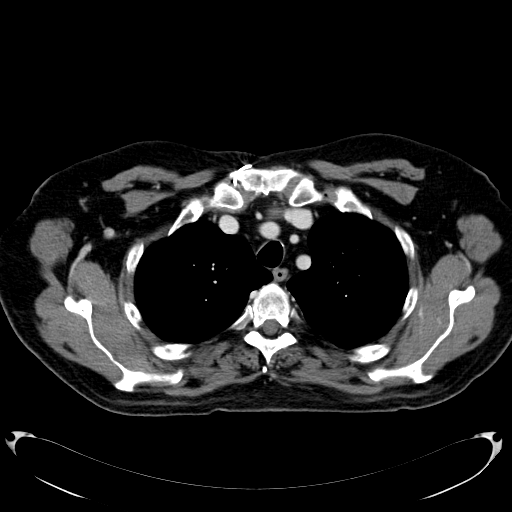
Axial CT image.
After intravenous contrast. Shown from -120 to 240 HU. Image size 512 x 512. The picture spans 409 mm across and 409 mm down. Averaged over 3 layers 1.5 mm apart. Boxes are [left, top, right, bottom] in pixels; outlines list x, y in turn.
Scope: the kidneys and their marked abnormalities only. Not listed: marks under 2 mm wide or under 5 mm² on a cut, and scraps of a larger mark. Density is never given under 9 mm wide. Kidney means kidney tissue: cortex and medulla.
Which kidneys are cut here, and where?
This slice is about 20 cm above the level of the kidneys and shows no kidney.
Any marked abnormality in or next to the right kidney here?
No.
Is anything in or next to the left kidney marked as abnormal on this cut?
No.